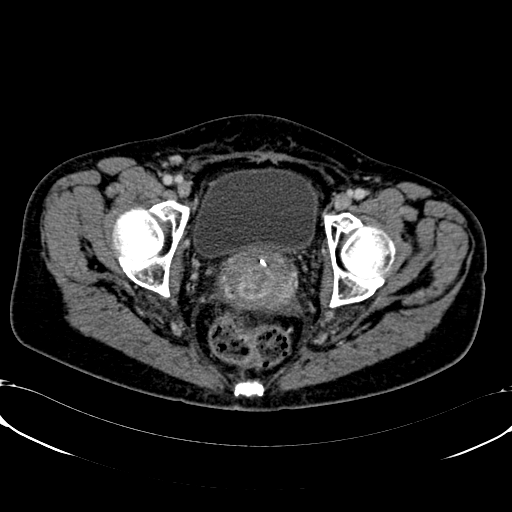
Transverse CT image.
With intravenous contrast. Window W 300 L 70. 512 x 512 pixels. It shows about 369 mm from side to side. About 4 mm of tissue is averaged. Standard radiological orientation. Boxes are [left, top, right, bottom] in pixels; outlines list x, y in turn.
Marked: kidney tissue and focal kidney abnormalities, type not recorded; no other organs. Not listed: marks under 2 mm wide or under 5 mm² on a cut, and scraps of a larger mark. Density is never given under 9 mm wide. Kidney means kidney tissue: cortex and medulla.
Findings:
This slice is roughly 15 cm below the level of the kidneys and shows no kidney.